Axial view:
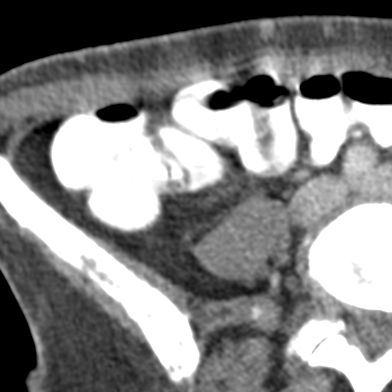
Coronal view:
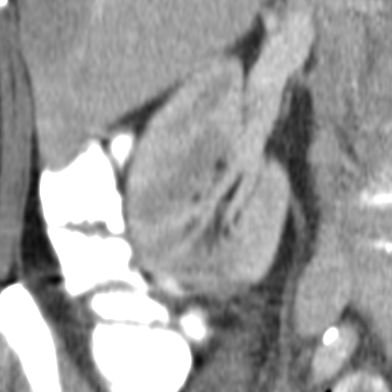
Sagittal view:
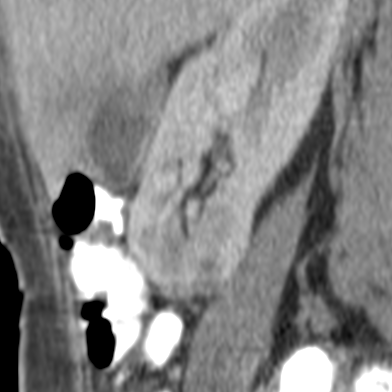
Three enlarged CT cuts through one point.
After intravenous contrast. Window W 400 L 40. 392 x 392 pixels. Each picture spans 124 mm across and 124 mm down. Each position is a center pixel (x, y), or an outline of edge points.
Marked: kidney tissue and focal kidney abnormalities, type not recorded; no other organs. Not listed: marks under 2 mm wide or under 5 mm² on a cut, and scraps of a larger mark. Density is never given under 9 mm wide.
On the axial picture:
On the right, this cut meets only the lesion; it joins the kidney tissue on other slices.
- Lesion of the right kidney, 10 mm, at center (234, 192).
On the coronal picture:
Right kidney tissue: outline (226, 58) (234, 58) (239, 61) (240, 83) (236, 89) (238, 95) (235, 99) (236, 105) (234, 108) (237, 113) (241, 141) (247, 153) (248, 162) (246, 164) (216, 163) (212, 166) (218, 176) (195, 198) (195, 209) (191, 217) (192, 221) (201, 230) (202, 236) (205, 239) (228, 238) (235, 227) (241, 206) (248, 194) (257, 188) (244, 180) (245, 172) (254, 167) (272, 167) (277, 169) (285, 187) (287, 209) (279, 227) (277, 240) (267, 269) (255, 284) (229, 299) (220, 300) (211, 295) (200, 295) (186, 286) (175, 285) (148, 270) (135, 244) (134, 227) (130, 219) (130, 169) (140, 151) (143, 138) (150, 132) (149, 121) (151, 118) (165, 109) (205, 63) (214, 59).
- Lesion of the right kidney, lower pole, 8 mm, at center (234, 302).
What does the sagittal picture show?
Right kidney tissue: outline (259, 0) (346, 1) (340, 19) (340, 33) (324, 74) (316, 112) (305, 121) (294, 142) (283, 172) (261, 196) (246, 236) (246, 241) (231, 270) (229, 279) (204, 295) (186, 299) (169, 286) (162, 285) (132, 251) (132, 231) (129, 217) (141, 194) (151, 150) (164, 113) (168, 108) (174, 82) (184, 72) (188, 60) (205, 51) (217, 49) (cut off by the picture's edge).
Right renal lesion, at center (208, 270); seen only at its margin on this cut.